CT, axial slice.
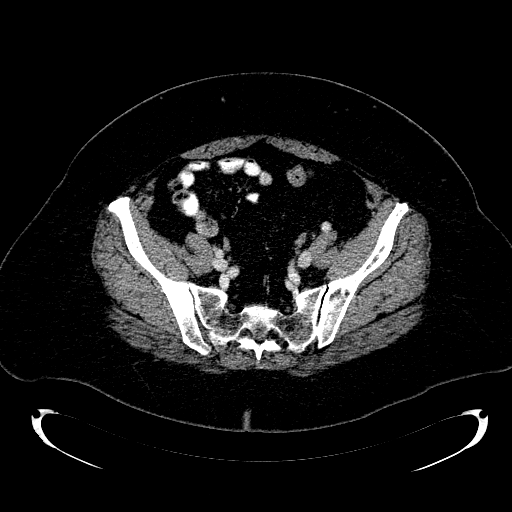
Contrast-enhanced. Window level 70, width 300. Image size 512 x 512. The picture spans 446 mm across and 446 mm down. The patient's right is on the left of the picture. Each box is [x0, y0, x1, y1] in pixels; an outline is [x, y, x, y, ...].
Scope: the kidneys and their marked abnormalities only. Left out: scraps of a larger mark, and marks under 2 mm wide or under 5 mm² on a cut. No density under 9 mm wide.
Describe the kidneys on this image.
The slice lies below the level of the kidneys, by roughly 8 cm; no kidney tissue is cut.